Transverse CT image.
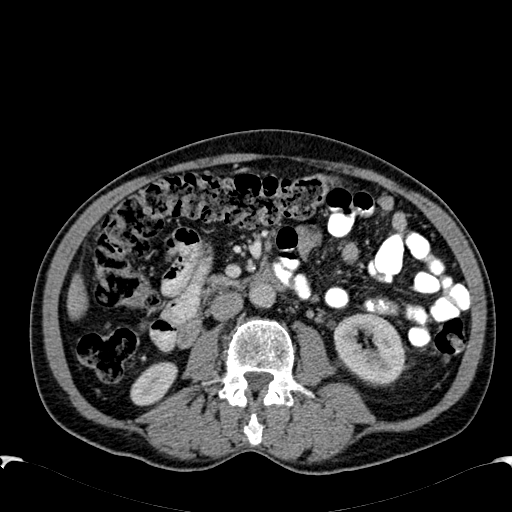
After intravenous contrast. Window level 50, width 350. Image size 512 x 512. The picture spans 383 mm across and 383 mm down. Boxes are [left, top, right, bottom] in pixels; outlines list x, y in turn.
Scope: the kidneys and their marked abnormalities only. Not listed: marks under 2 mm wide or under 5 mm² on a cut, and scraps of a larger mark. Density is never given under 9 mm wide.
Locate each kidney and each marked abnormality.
The right renal parenchyma is at [129, 361, 179, 407]; the slice crosses its lower pole. Left kidney [333, 312, 407, 386].
No focal abnormality is marked in either kidney on this image.